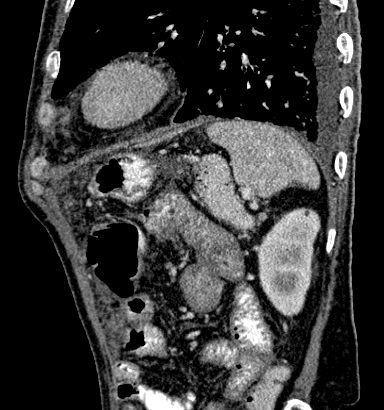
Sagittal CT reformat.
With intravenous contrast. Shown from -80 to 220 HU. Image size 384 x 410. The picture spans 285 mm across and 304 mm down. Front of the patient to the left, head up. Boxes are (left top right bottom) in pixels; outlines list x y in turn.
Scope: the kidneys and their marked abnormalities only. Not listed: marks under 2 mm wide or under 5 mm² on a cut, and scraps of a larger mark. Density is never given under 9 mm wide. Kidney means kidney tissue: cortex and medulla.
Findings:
Left kidney (255 206 324 318).
Left renal focal abnormality, at (304 209 310 217); under 5 mm on this cut.